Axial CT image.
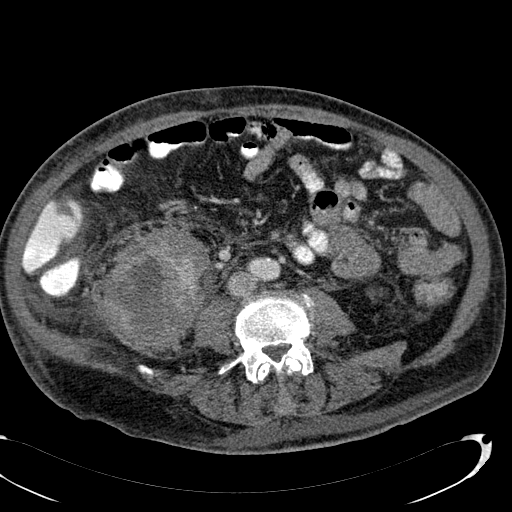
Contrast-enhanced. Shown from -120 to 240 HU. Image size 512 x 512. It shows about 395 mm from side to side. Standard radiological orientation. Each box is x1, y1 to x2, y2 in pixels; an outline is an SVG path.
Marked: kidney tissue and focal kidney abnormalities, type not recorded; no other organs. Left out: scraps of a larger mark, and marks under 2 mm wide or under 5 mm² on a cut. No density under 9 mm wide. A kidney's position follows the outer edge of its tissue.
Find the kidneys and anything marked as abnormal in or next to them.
Right kidney tissue: in two parts, x1=111 y1=330 x2=142 y2=355 and outline M208 270H210L211 274V285L209 293L206 295L202 287V274L205 273Z. Left kidney x1=376 y1=287 x2=387 y2=299.
| Finding and side | Description | Size on this cut | Attenuation | Position |
|---|---|---|---|---|
| focal lesion, right kidney | - | 101 mm | about 45 HU inside | outline M157 226H175L190 231L200 238L204 246L209 251L210 257V269L202 275V286L206 294V303L191 328L189 334L181 342V346L177 353L149 354L140 352L128 343H126L114 332L109 330L94 312L89 302V294L91 292L92 285L98 278L104 276L112 266L115 252L118 247L119 238L125 234H132L137 229H142L146 232L148 229Z |
No focal lesion is recorded in the left kidney on this cut.